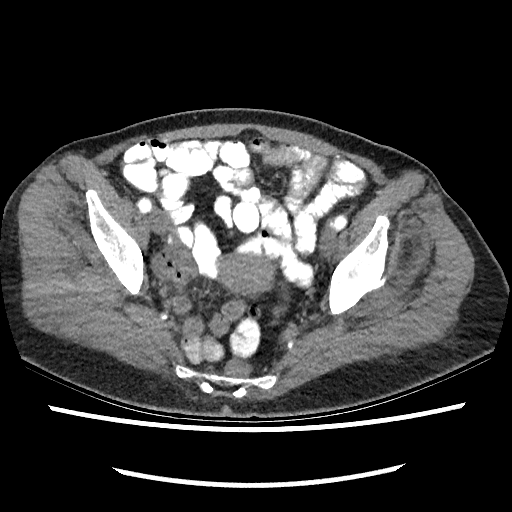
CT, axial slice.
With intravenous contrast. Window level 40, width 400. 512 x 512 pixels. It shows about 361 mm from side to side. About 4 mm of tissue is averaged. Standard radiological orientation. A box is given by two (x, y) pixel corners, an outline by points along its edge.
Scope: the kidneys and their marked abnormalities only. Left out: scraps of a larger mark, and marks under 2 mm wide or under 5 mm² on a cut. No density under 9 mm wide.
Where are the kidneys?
The slice lies below the level of the kidneys, by roughly 9 cm; no kidney tissue is cut.
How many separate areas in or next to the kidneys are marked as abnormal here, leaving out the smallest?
None.